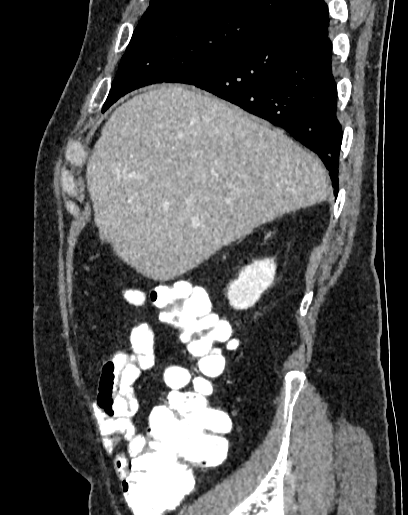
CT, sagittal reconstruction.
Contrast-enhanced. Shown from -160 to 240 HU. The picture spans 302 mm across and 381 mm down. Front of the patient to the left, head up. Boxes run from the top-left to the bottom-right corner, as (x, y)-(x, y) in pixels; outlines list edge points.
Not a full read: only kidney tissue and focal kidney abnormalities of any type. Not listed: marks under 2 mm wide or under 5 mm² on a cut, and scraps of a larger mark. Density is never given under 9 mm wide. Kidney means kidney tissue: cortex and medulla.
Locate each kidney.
The right renal parenchyma is at (227, 257)-(275, 310).
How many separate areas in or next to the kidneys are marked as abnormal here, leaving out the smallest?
None.
No focal abnormality is marked in the right kidney on this image.